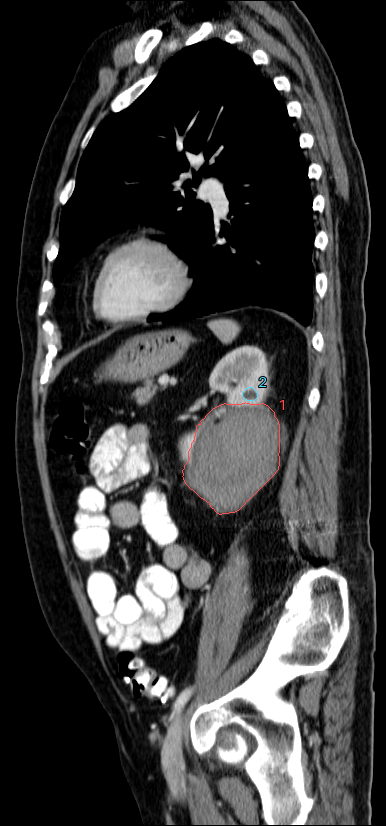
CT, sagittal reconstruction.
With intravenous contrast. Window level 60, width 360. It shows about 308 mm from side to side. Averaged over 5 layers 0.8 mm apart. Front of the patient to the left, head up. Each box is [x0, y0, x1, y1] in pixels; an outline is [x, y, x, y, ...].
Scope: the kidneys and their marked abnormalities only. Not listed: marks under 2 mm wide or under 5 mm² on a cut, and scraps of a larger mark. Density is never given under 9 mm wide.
Left kidney tissue: in two parts, outline [195, 432, 197, 432, 197, 437, 195, 440, 196, 443, 193, 445, 193, 449, 191, 450, 190, 453, 190, 462, 184, 464, 184, 460, 182, 454, 180, 452, 182, 439, 185, 436] and outline [245, 345, 257, 346, 263, 351, 267, 358, 269, 366, 268, 386, 271, 394, 261, 402, 260, 406, 227, 406, 226, 405, 228, 402, 226, 396, 222, 392, 219, 392, 215, 389, 210, 389, 209, 379, 220, 359, 230, 351, 233, 351, 238, 347, 242, 347].
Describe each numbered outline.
1. Abnormality of the left kidney, 93 x 71 mm, average density 60 HU, darker than the nearby kidney tissue (about 120 HU).
2. 10 x 9 mm abnormality of the left kidney.